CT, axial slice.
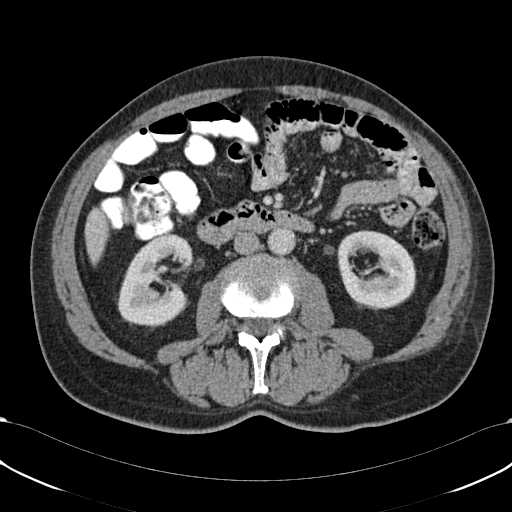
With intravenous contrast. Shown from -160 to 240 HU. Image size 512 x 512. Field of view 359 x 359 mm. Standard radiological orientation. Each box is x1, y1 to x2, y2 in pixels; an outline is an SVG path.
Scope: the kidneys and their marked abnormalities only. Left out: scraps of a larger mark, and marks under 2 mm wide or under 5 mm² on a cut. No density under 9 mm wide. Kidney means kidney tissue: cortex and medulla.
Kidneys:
The right renal parenchyma is at x1=116 y1=233 x2=195 y2=329; the slice crosses its mid portion. The left renal parenchyma is at x1=336 y1=229 x2=417 y2=310.
No focal lesion is recorded in either kidney on this cut.